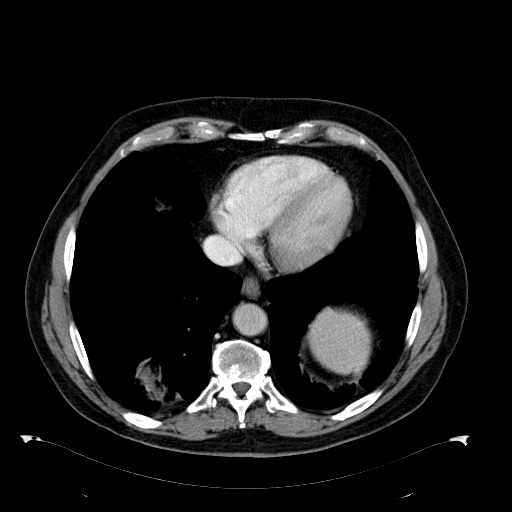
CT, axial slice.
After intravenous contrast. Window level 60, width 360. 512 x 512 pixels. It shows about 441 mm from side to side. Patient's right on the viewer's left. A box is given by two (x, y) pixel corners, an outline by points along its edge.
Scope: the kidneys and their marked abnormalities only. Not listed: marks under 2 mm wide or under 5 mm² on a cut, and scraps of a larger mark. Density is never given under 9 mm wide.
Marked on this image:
This slice is roughly 5 cm above the level of the kidneys and shows no kidney.